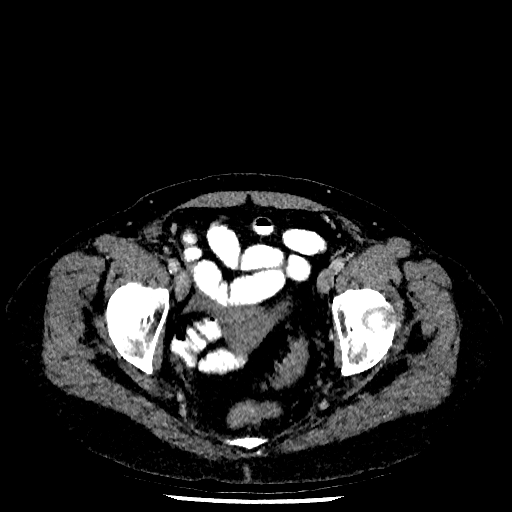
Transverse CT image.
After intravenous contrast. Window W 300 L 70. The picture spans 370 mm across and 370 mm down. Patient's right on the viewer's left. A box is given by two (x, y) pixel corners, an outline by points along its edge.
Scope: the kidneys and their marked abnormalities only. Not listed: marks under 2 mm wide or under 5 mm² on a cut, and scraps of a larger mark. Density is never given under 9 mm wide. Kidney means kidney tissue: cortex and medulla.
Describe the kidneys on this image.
No kidney is on this slice, which lies about 12 cm below the level of the kidneys.